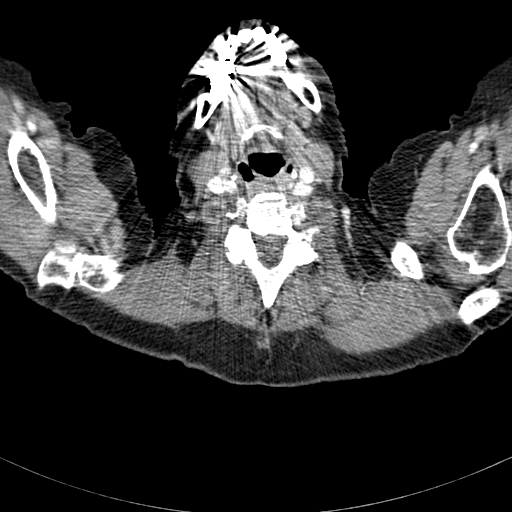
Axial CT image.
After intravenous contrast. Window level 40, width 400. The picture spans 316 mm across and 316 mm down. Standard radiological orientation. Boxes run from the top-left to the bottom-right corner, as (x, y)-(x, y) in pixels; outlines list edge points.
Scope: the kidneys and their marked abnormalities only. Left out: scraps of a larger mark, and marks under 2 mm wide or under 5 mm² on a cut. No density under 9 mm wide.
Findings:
This slice is roughly 21 cm above the level of the kidneys and shows no kidney.